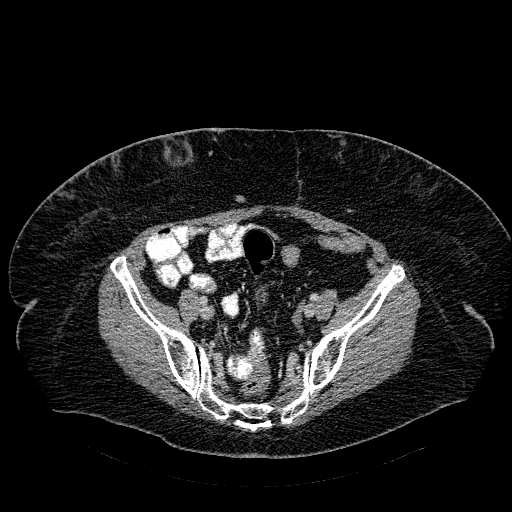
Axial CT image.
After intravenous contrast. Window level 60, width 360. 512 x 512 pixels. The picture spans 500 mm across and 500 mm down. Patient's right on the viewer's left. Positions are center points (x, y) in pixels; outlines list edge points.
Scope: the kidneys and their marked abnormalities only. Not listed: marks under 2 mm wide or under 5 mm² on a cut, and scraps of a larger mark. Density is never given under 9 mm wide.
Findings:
No kidney is on this slice, which lies roughly 13 cm below the level of the kidneys.